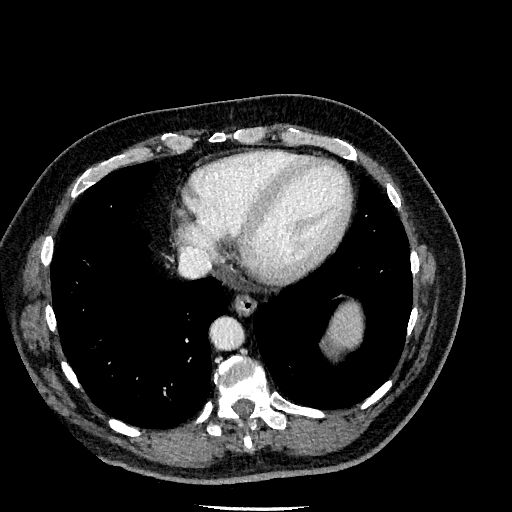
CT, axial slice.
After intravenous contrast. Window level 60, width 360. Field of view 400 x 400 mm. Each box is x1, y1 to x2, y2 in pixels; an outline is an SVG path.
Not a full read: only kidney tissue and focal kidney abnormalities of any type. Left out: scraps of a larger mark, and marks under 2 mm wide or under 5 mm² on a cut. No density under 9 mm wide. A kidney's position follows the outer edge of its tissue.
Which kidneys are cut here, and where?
No kidney is on this slice, which lies about 4 cm above the level of the kidney.
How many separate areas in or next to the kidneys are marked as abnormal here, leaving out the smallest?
None.